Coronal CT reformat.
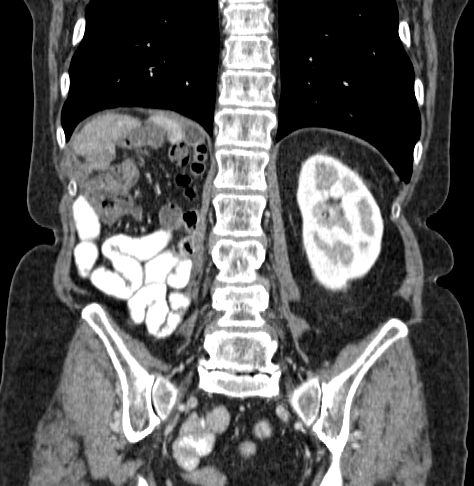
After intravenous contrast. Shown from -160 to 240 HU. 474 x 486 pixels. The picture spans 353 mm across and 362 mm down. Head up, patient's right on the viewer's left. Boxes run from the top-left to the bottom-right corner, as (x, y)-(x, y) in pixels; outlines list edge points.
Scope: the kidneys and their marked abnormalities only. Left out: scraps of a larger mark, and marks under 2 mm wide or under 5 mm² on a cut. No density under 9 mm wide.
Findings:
The right kidney is absent. The left renal parenchyma is at (295, 151)-(385, 292).
No focal abnormality is recorded in the left kidney on this cut.